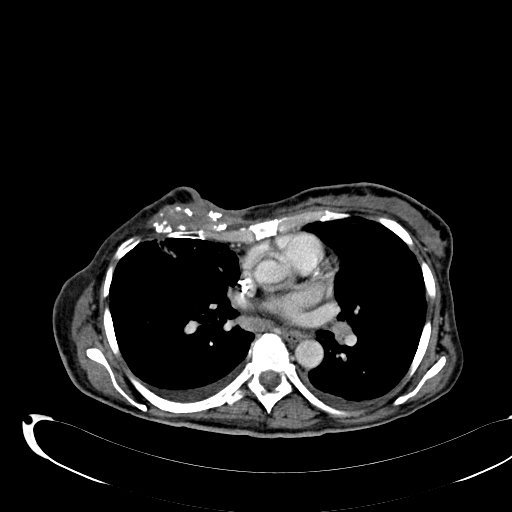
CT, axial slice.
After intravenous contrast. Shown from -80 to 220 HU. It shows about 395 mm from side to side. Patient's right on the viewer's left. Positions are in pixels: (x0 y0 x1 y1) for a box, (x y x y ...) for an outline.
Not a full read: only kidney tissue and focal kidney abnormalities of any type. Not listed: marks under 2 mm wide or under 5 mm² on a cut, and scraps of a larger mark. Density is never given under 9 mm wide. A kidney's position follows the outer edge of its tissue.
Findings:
This slice is about 11 cm above the level of the kidneys and shows no kidney.